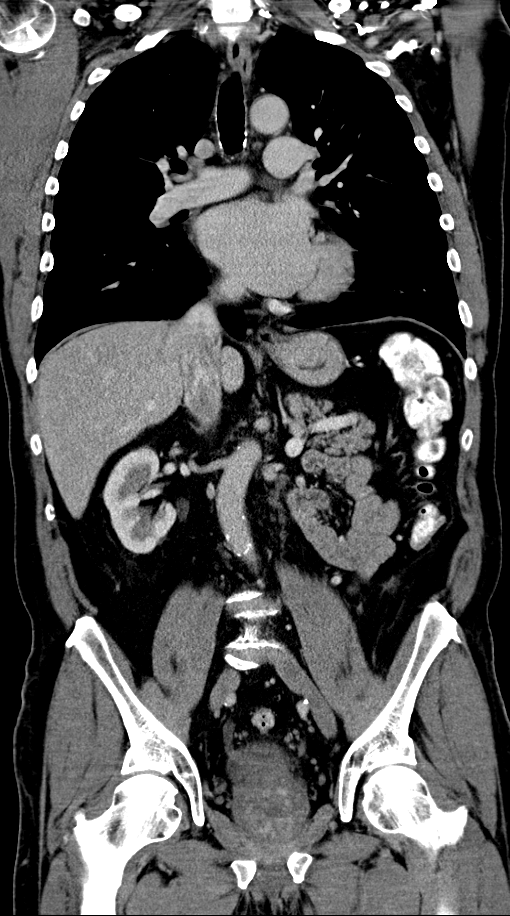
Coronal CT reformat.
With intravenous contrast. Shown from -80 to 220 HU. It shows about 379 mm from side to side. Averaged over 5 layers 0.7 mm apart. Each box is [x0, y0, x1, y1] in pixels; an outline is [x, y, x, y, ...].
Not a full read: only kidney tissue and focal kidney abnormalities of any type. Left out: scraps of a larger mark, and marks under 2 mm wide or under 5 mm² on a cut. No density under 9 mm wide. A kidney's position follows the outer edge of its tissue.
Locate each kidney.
The right renal parenchyma is at [101, 447, 178, 556]. The left kidney is not seen on this cut.
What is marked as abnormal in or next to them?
No lesion is recorded in the right kidney on this cut.